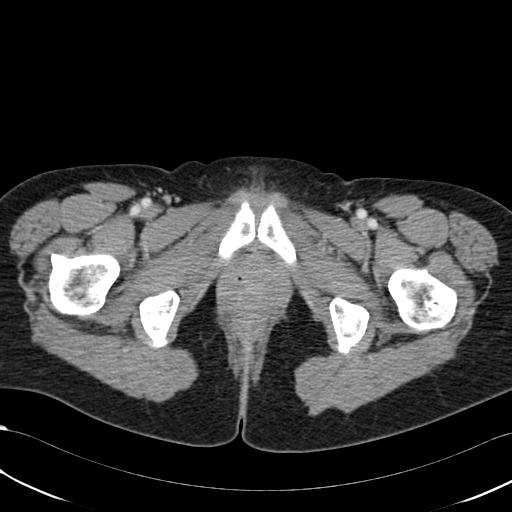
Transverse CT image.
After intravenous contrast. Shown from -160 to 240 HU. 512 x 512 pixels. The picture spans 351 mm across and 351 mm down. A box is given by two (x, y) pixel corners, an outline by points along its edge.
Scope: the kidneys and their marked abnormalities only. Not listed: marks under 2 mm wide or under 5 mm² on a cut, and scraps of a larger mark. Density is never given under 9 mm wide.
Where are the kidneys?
No kidney is on this slice, which lies roughly 21 cm below the level of the kidneys.
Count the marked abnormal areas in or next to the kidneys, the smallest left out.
None.